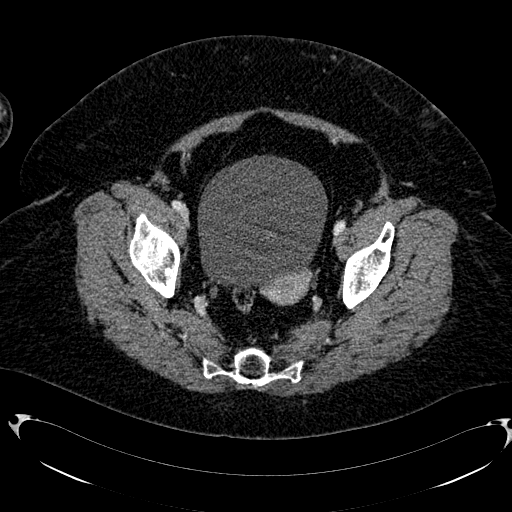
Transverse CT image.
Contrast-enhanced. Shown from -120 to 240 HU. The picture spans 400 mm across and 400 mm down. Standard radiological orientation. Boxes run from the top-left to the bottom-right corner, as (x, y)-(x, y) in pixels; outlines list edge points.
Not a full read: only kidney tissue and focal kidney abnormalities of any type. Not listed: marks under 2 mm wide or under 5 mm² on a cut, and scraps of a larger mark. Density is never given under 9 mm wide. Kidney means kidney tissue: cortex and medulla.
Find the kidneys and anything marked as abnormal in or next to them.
This slice is about 10 cm below the level of the kidneys and shows no kidney.